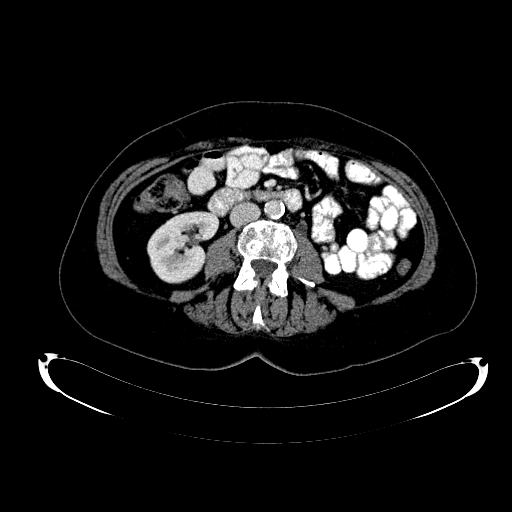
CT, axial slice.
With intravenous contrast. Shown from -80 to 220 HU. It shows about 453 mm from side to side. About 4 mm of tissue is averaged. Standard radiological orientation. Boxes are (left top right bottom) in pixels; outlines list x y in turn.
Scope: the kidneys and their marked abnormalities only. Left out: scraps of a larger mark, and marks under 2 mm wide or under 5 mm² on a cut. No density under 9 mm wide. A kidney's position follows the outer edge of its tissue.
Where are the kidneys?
Right kidney tissue: (145 210 221 285). The left kidney is not seen on this cut.
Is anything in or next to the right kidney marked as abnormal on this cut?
No. No focal lesion is recorded in the right kidney on this cut.
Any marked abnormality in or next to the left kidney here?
No.